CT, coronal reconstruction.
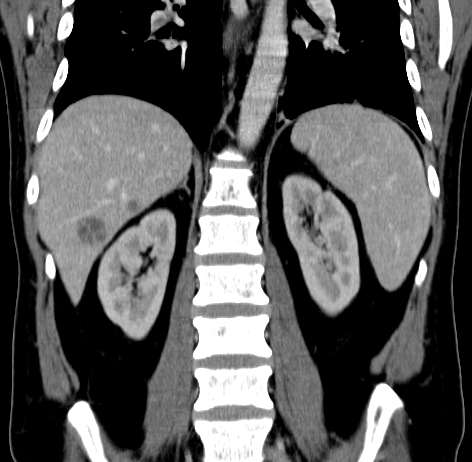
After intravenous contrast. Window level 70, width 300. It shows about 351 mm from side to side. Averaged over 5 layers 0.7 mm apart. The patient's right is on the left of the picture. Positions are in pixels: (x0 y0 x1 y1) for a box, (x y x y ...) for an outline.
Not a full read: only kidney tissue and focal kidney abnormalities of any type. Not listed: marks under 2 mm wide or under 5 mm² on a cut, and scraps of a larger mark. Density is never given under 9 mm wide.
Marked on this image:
The right renal parenchyma is at (96 207 178 342). Left kidney (280 173 362 318).
No focal abnormality is recorded in either kidney on this cut.